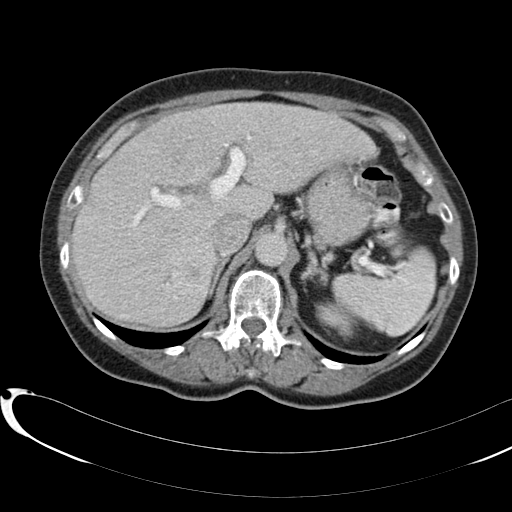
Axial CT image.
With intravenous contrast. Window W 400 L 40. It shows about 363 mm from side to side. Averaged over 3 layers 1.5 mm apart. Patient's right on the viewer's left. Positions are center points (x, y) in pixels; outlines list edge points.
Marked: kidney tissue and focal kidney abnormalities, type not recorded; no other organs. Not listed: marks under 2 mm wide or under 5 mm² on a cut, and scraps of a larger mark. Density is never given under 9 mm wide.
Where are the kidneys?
No right kidney on this image. Left kidney tissue: outline (320, 305) (336, 305) (339, 307) (340, 311) (351, 320) (351, 334) (350, 336) (344, 336) (343, 334) (340, 333) (340, 331) (338, 329) (336, 329) (335, 327) (331, 327) (328, 324) (324, 324) (317, 317) (317, 306); the slice crosses its upper pole.
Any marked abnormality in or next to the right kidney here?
No.
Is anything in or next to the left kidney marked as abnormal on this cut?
No. No focal abnormality is marked in the left kidney on this image.